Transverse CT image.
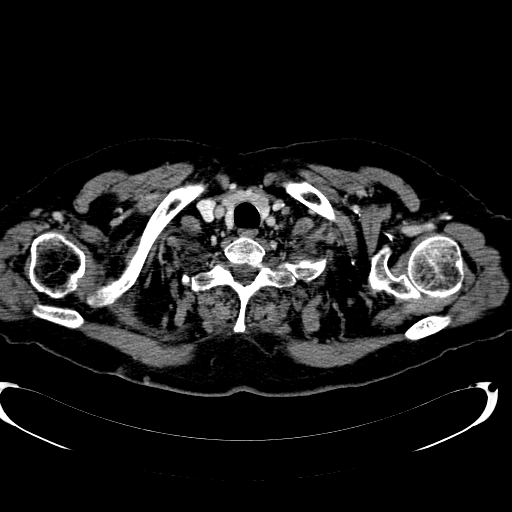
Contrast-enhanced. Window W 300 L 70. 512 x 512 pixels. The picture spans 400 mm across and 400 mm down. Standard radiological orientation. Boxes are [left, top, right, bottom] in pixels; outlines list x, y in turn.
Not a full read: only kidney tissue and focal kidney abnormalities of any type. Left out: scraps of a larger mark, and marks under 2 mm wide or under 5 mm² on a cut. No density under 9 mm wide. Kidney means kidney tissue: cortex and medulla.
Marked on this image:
No kidney is on this slice, which lies about 29 cm above the level of the kidneys.